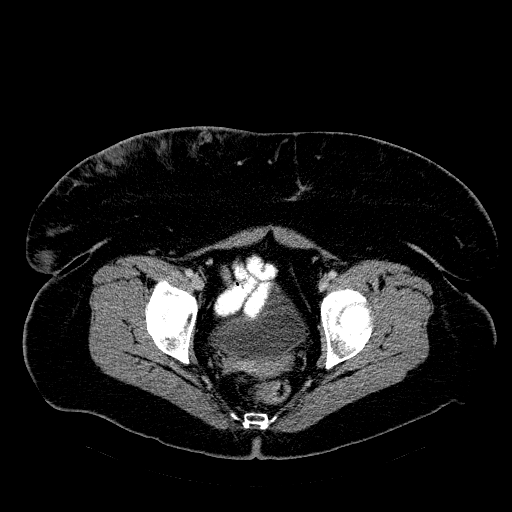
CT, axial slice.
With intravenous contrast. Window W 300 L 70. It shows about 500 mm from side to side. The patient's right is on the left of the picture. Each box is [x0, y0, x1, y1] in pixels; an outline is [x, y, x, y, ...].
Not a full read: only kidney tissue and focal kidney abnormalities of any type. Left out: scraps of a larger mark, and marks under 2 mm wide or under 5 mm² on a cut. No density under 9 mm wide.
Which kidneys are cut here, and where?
No kidney is on this slice, which lies roughly 18 cm below the level of the kidneys.
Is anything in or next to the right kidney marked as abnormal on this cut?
No.
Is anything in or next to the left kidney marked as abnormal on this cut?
No.